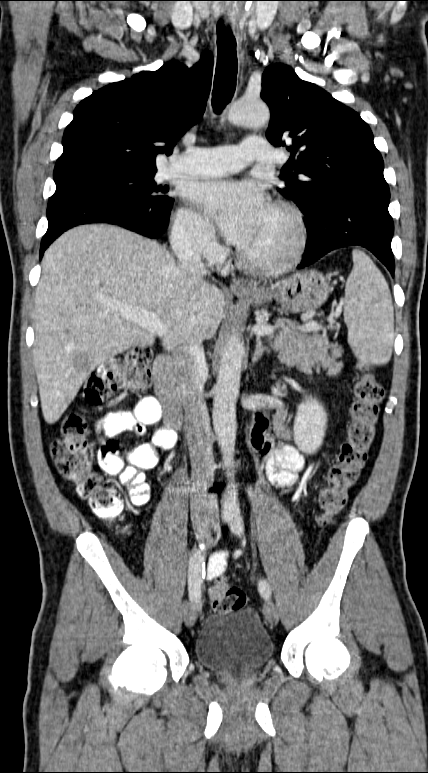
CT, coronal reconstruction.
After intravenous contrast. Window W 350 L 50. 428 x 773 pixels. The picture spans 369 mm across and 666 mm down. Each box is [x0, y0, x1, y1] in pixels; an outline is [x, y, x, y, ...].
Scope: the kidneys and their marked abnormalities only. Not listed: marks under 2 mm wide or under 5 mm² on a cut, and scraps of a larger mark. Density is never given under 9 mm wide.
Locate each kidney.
The right kidney is not seen on this cut. The left renal parenchyma is at [292, 399, 328, 457].
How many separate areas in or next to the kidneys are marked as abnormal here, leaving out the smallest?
None.
No focal lesion is recorded in the left kidney on this cut.